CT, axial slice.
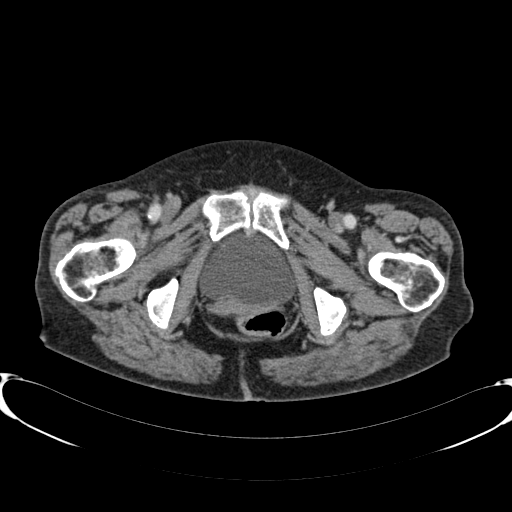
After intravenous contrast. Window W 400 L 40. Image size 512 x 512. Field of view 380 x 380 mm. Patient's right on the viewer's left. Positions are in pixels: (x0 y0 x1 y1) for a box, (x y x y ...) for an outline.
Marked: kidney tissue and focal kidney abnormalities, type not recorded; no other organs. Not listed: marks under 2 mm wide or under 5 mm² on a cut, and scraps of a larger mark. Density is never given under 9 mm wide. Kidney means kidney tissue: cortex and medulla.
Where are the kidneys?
The slice lies below the level of the kidney, by roughly 16 cm; no kidney tissue is cut.
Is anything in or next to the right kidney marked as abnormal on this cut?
No.
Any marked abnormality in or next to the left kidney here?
No.